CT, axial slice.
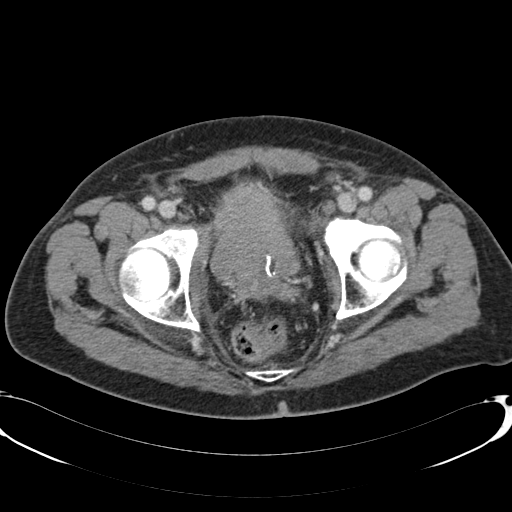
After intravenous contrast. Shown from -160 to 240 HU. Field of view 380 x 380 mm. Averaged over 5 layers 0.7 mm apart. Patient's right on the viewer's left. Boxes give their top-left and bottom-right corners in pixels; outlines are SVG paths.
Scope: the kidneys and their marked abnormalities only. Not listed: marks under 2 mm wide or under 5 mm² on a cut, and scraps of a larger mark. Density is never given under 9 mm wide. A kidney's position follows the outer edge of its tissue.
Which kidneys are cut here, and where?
The slice lies below the level of the kidneys, by about 16 cm; no kidney tissue is cut.
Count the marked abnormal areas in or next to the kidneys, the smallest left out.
None.